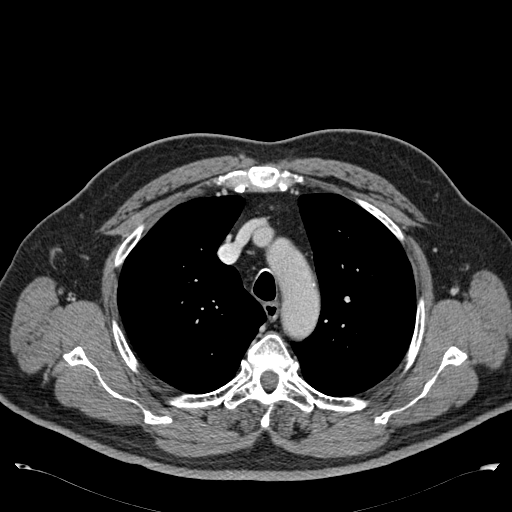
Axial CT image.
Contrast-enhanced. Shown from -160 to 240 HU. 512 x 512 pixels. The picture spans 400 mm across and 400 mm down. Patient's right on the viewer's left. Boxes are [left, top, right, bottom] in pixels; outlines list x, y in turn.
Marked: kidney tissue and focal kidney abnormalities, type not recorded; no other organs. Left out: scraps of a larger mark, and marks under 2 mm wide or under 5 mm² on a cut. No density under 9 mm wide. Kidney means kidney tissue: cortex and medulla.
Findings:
No kidney is on this slice, which lies roughly 20 cm above the level of the kidneys.